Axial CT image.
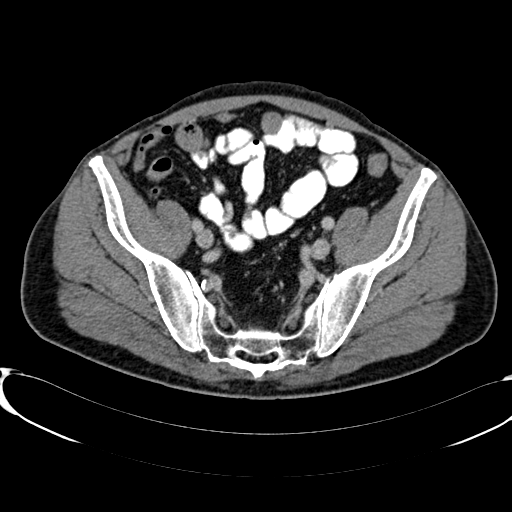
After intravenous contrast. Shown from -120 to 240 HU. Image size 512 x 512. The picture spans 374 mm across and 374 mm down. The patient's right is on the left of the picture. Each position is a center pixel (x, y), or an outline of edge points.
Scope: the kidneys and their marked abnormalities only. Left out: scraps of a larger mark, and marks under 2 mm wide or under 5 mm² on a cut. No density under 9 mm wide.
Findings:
This slice is about 12 cm below the level of the kidneys and shows no kidney.